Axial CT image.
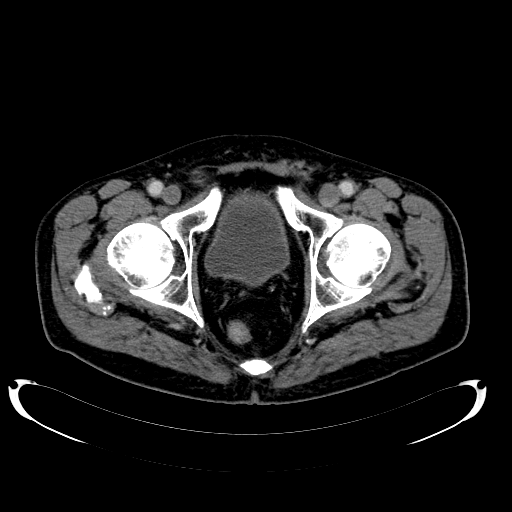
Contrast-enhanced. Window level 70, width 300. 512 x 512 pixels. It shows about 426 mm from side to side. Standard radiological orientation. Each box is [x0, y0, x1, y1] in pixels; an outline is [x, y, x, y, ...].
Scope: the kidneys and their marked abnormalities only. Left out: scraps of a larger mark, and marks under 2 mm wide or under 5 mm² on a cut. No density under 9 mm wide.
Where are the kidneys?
No kidney is on this slice, which lies roughly 16 cm below the level of the kidneys.
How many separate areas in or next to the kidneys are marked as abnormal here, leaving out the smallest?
None.